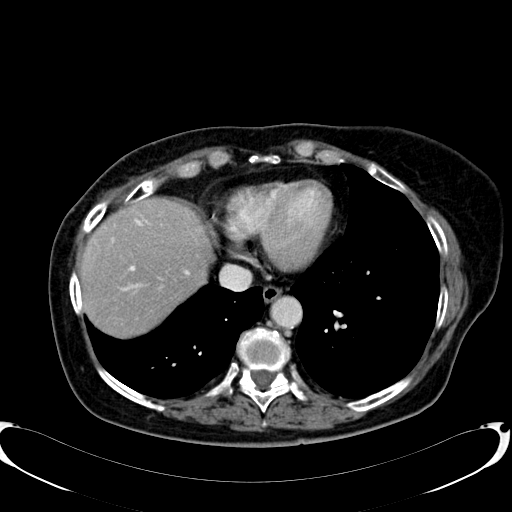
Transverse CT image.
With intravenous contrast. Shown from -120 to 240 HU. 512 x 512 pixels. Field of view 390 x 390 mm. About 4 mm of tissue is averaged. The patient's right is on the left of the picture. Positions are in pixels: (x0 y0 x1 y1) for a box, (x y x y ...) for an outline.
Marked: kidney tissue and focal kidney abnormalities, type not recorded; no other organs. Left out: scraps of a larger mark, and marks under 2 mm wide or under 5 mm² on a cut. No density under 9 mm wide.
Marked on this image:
The slice lies above the level of the kidney, by roughly 7 cm; no kidney tissue is cut.